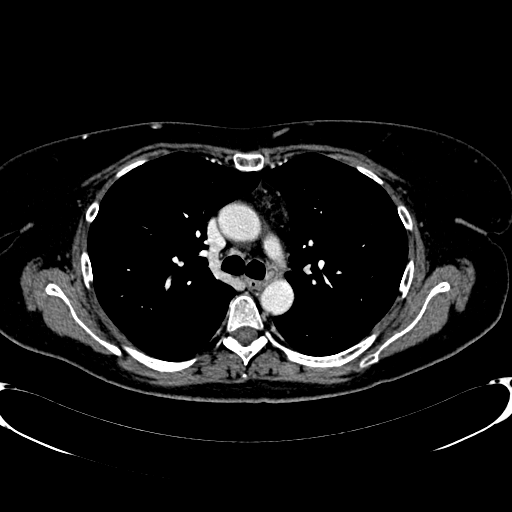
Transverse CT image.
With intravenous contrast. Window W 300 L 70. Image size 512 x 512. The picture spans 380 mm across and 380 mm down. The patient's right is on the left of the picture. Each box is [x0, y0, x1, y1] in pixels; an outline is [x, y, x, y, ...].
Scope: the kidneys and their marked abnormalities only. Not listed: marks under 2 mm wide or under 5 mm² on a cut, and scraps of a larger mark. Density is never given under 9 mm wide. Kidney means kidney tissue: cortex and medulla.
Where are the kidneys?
No kidney is on this slice, which lies about 18 cm above the level of the kidney.
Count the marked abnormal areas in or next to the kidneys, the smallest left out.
None.